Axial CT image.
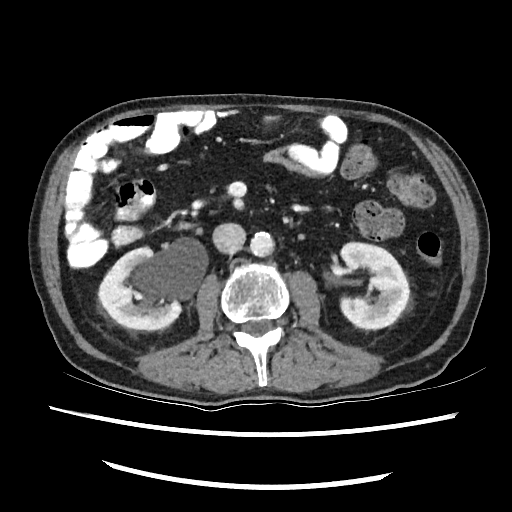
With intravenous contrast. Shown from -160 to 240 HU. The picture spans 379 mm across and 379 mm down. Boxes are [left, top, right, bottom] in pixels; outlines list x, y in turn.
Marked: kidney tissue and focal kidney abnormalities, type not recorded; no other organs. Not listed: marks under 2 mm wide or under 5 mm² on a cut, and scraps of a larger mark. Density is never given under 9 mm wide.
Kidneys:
The right renal parenchyma is at [97, 245, 183, 333]; the slice crosses its interpolar region. The left renal parenchyma is at [338, 240, 411, 332], at the level of its interpolar region.
No abnormality is recorded in either kidney on this cut.